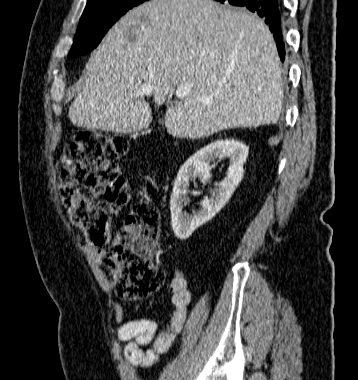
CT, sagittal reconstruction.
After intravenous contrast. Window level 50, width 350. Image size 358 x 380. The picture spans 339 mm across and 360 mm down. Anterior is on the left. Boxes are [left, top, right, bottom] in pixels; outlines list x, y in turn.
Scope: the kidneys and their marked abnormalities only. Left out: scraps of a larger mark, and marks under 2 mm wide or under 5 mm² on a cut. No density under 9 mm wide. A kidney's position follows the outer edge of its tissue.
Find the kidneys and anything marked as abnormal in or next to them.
Right kidney tissue: [168, 137, 250, 243].